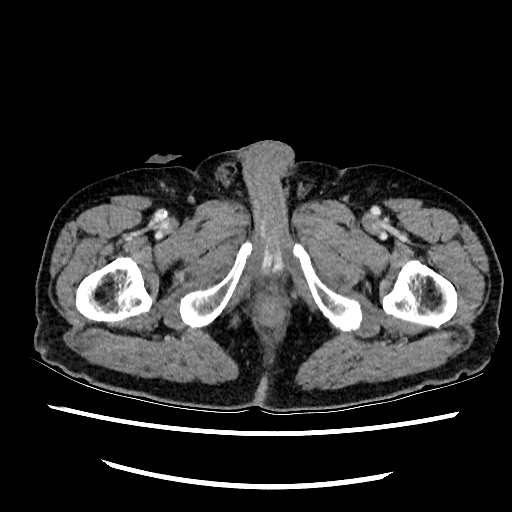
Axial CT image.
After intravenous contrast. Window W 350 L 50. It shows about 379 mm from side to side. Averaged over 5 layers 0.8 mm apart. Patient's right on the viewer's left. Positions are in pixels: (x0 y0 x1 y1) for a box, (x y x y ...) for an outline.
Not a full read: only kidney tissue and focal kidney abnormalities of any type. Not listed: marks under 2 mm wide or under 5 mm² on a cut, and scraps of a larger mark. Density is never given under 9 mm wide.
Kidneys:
The slice lies below the level of the kidneys, by about 24 cm; no kidney tissue is cut.